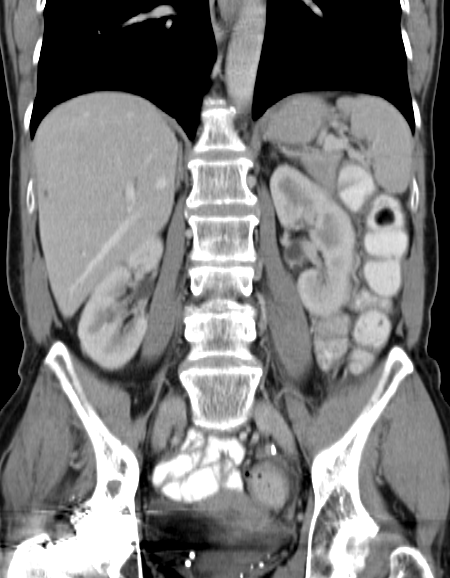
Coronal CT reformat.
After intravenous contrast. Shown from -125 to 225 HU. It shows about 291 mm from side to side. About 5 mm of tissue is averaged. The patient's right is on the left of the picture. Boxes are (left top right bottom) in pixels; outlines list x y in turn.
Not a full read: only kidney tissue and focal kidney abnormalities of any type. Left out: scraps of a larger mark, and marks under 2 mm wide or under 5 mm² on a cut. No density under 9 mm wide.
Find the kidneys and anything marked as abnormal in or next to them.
Right kidney tissue: outline (152 235 157 235 160 238 163 246 162 256 156 268 150 272 134 271 131 275 130 282 125 292 119 300 125 312 122 322 122 325 124 328 131 323 136 315 139 313 143 302 146 302 145 316 147 329 145 331 145 336 131 360 122 368 117 370 110 370 94 362 84 352 80 340 78 338 79 320 97 284 106 274 124 261 125 255 128 251 131 250 143 239). Left kidney tissue: outline (281 167 295 169 316 184 327 196 332 199 344 211 348 219 354 226 356 239 354 250 354 270 350 285 350 295 341 312 328 318 311 316 304 305 301 296 299 278 303 271 306 269 324 269 326 266 323 262 323 257 318 246 312 241 313 238 311 235 311 227 309 225 292 228 286 228 281 225 277 211 273 203 270 188 270 180 274 171).
No lesion is recorded in the left kidney on this cut.